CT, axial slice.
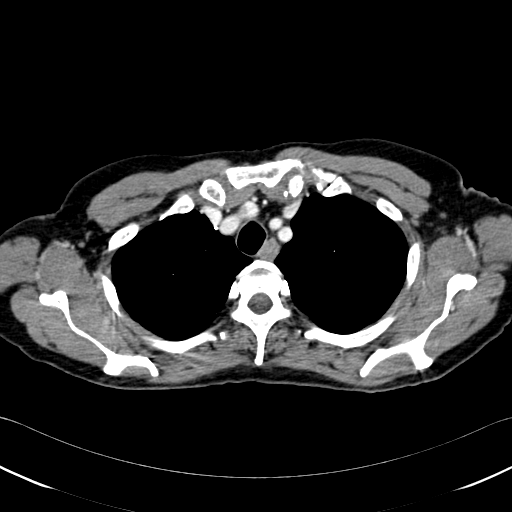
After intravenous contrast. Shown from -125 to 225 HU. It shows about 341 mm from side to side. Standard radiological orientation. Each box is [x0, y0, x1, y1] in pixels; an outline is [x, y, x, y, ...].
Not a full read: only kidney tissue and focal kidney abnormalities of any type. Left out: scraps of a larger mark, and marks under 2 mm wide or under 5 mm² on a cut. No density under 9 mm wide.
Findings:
The slice lies above the level of the kidneys, by about 20 cm; no kidney tissue is cut.